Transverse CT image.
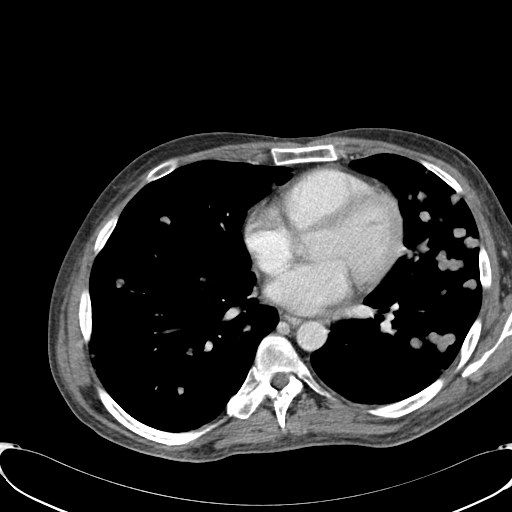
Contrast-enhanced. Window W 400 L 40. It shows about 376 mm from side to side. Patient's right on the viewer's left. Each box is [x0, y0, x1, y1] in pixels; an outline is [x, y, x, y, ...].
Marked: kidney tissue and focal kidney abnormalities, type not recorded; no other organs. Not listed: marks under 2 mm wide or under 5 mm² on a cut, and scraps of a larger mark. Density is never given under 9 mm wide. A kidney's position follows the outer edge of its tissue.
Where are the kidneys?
This slice is roughly 12 cm above the level of the kidneys and shows no kidney.
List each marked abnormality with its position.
None.